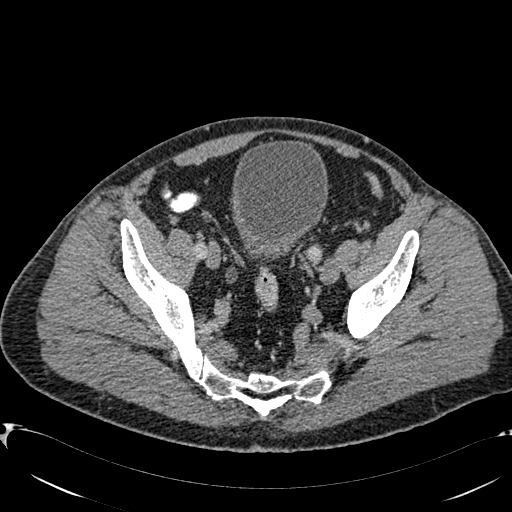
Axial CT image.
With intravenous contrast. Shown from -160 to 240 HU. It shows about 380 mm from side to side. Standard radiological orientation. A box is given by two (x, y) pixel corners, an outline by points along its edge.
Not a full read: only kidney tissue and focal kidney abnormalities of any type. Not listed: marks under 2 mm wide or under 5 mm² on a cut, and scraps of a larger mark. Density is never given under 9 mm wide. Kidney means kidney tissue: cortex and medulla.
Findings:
The slice lies below the level of the kidney, by roughly 13 cm; no kidney tissue is cut.